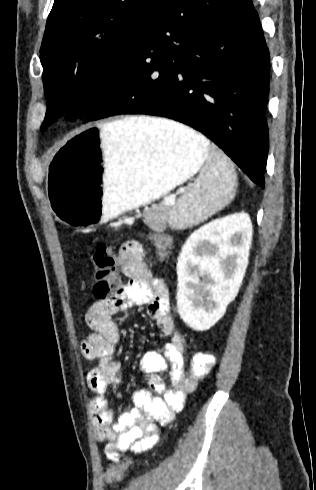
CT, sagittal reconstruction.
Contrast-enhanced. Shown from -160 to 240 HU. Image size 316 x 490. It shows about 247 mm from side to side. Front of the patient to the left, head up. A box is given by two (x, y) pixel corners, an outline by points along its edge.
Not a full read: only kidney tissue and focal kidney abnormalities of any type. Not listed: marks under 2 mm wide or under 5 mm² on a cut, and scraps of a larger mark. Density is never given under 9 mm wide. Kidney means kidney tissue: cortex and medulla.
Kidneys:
Left kidney tissue: outline (239, 213) (246, 213) (253, 225) (252, 244) (250, 246) (250, 258) (243, 276) (243, 283) (237, 292) (235, 299) (226, 308) (216, 324) (204, 330) (194, 329) (184, 323) (177, 309) (177, 286) (179, 276) (176, 269) (178, 266) (178, 258) (180, 252) (185, 244) (185, 241) (189, 236) (193, 232) (204, 226) (205, 224) (211, 223) (219, 217) (236, 215).
No abnormality is recorded in the left kidney on this cut.